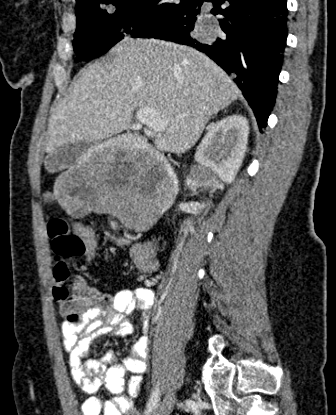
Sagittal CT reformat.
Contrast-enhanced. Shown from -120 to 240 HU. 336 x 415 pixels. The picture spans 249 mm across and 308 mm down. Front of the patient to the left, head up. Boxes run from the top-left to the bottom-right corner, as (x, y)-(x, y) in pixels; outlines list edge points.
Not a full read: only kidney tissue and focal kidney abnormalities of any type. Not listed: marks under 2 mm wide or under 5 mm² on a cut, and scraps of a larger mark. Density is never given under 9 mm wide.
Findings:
Right kidney tissue: outline (235, 114) (241, 115) (247, 119) (249, 124) (249, 135) (246, 146) (247, 150) (244, 159) (232, 179) (219, 184) (213, 187) (208, 192) (203, 193) (200, 190) (198, 182) (194, 180) (192, 177) (192, 169) (196, 162) (198, 147) (202, 139) (205, 137) (214, 123) (218, 122) (227, 116).
No focal abnormality is marked in the right kidney on this image.